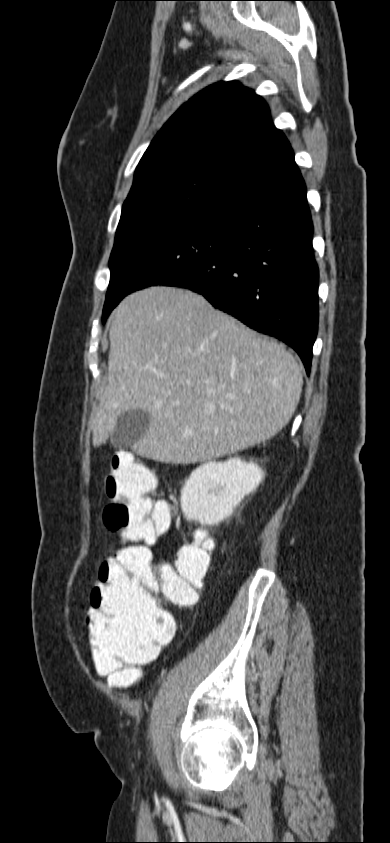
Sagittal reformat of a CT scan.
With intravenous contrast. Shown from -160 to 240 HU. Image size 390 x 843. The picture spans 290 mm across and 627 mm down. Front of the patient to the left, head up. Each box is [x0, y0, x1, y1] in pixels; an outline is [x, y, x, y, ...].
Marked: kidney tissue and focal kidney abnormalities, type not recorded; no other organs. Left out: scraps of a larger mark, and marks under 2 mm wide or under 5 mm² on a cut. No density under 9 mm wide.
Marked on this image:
Right kidney tissue: [178, 456, 266, 526].
No focal abnormality is recorded in the right kidney on this cut.